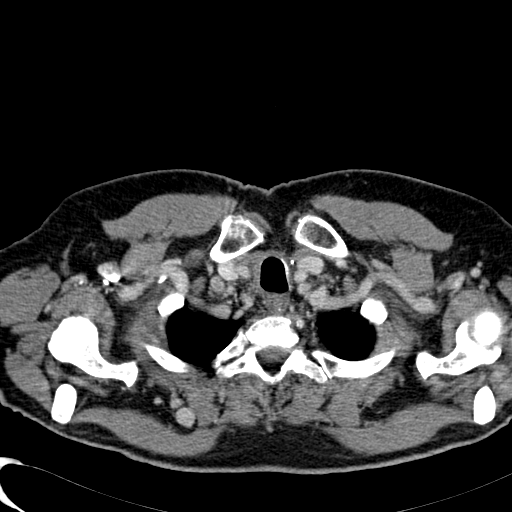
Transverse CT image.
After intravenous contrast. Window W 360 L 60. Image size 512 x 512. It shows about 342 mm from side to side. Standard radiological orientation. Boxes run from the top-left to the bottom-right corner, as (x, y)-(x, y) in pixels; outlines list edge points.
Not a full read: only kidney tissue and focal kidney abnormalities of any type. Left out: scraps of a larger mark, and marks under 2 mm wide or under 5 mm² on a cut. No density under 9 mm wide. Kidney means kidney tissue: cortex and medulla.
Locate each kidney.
This slice is roughly 26 cm above the level of the kidneys and shows no kidney.
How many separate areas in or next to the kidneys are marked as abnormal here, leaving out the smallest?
None.